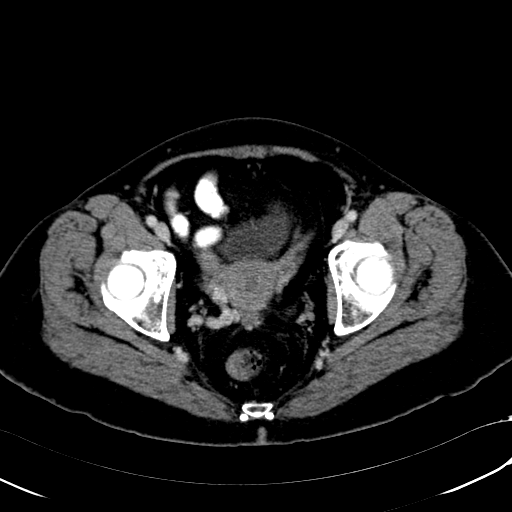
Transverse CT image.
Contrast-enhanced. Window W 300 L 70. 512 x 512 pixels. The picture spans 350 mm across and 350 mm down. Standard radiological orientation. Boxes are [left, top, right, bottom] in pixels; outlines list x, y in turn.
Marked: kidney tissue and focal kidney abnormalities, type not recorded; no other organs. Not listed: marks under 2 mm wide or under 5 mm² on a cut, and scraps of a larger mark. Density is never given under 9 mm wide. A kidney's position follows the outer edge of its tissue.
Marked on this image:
No kidney is on this slice, which lies about 14 cm below the level of the kidneys.